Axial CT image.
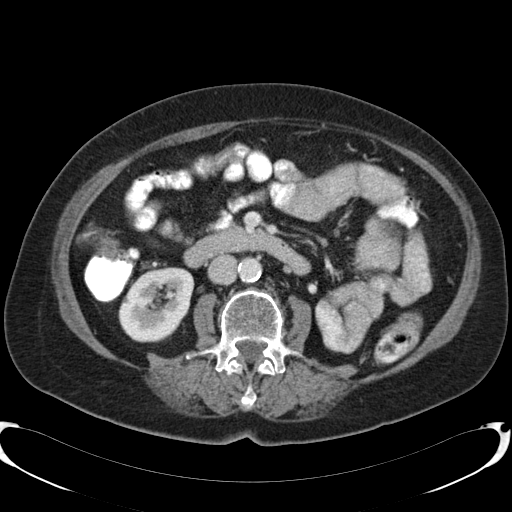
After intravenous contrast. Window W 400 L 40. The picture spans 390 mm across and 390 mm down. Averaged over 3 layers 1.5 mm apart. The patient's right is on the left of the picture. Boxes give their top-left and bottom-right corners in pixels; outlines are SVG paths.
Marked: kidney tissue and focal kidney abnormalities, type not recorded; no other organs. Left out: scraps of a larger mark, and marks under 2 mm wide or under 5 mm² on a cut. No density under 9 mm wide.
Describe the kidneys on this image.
Right kidney tissue: outline M167 268L184 269L193 277L194 288L192 291V295L190 296L188 310L182 317L179 326L176 330L165 339L159 341H145L144 343L141 341L134 340L132 337L127 335L126 332L123 330L121 320L119 319V310L121 309L122 303L128 302L129 300L126 296L127 293L129 292L131 286L143 274L153 272L154 270Z. The left kidney is absent.
[{"finding": "lesion", "kidney": "right", "site": "lateral part", "size": "6 by 6 mm", "location": "x1=120 y1=295 x2=130 y2=304"}]